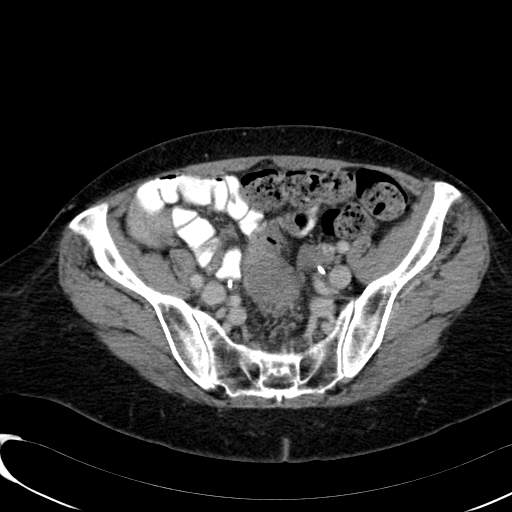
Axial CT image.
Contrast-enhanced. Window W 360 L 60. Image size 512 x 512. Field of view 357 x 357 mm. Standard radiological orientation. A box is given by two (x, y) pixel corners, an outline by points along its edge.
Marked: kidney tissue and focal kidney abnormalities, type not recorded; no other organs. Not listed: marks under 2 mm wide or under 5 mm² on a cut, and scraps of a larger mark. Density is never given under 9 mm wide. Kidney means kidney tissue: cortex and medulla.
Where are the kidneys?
The slice lies below the level of the kidneys, by roughly 10 cm; no kidney tissue is cut.
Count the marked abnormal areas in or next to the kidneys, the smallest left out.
None.